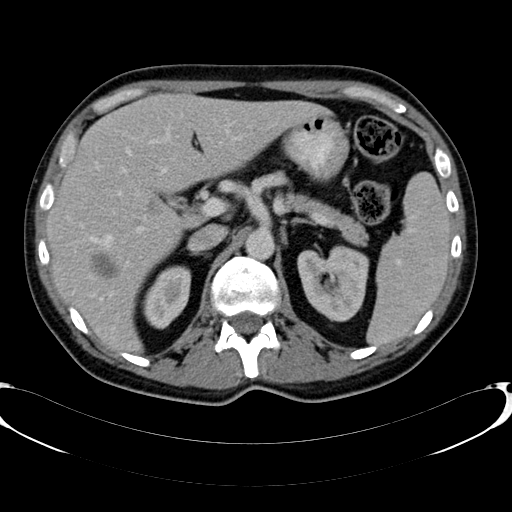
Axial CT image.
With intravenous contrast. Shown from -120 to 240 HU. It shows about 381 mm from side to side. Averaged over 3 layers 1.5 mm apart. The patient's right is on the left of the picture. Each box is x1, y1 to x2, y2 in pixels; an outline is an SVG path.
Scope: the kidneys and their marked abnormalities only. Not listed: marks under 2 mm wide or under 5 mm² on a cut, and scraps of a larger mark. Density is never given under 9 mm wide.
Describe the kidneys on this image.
Right kidney tissue: x1=142 y1=265 x2=193 y2=330; the slice crosses its upper third. The left renal parenchyma is at x1=295 y1=245 x2=370 y2=323.
No focal abnormality is marked in either kidney on this image.